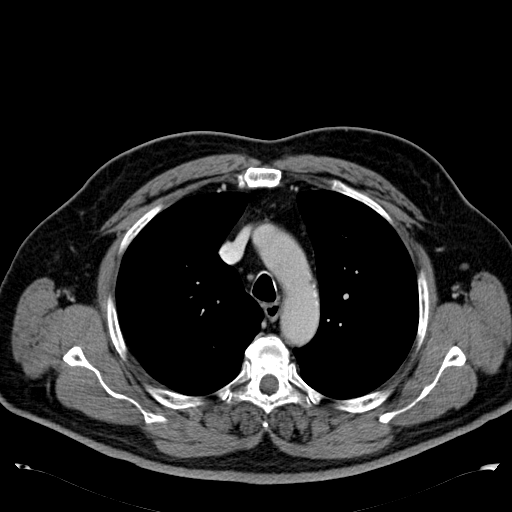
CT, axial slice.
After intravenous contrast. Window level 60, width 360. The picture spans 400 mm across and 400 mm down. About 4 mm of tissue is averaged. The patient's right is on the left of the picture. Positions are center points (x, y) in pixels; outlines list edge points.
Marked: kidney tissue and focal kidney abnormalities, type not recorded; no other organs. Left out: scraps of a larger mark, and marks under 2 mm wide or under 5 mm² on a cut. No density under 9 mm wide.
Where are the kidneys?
No kidney is on this slice, which lies about 20 cm above the level of the kidneys.
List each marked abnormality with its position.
None.